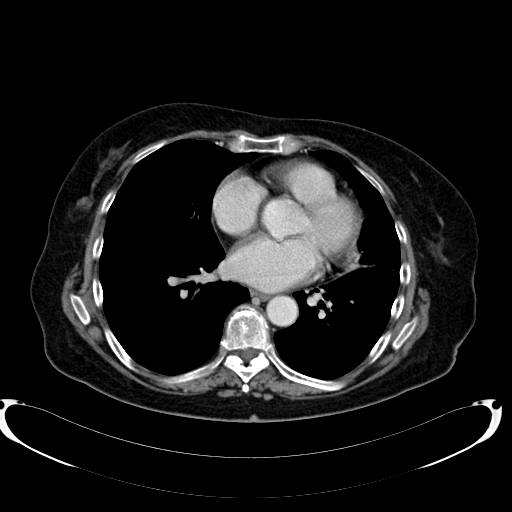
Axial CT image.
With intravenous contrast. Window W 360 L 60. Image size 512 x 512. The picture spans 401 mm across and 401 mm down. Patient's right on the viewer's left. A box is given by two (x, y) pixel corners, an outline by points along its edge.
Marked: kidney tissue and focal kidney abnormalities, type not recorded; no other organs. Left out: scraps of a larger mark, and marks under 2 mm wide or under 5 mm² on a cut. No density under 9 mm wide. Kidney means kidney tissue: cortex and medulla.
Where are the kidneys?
This slice is about 9 cm above the level of the kidneys and shows no kidney.
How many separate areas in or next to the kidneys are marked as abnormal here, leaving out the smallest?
None.